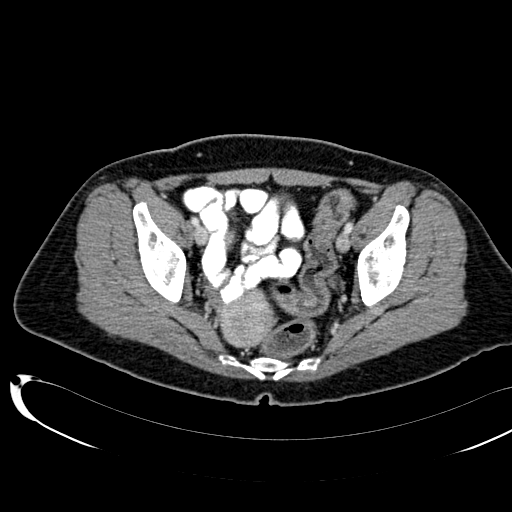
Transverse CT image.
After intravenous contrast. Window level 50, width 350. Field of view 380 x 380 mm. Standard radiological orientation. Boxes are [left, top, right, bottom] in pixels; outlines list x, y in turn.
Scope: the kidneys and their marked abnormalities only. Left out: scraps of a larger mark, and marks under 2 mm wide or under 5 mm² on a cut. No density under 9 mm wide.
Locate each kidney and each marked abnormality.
The slice lies below the level of the kidneys, by roughly 13 cm; no kidney tissue is cut.